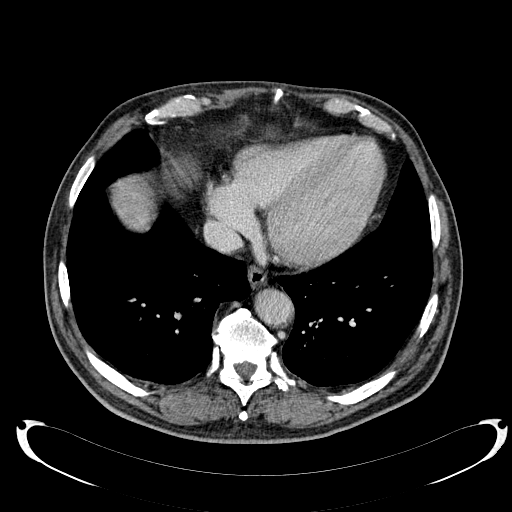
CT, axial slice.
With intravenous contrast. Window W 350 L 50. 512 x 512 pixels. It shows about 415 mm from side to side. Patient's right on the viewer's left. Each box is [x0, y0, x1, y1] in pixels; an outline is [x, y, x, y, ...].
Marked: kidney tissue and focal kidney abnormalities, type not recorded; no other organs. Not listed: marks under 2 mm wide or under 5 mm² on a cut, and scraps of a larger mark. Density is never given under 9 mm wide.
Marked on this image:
This slice is about 9 cm above the level of the kidneys and shows no kidney.